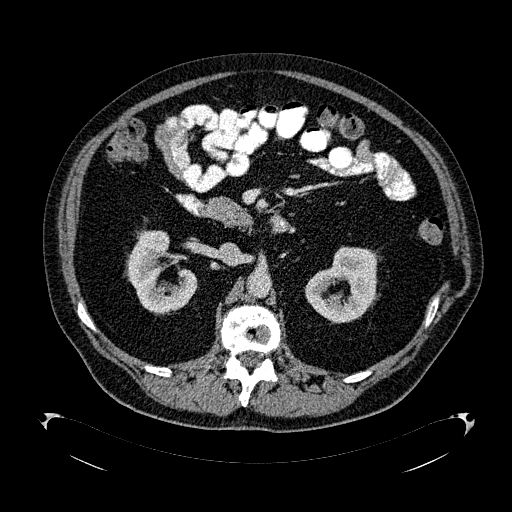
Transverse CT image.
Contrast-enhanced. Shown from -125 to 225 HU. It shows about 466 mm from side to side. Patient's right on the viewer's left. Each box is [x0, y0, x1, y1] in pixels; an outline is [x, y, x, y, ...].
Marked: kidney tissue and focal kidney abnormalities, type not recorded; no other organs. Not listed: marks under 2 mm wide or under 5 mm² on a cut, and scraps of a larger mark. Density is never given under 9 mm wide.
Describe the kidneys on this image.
Right kidney tissue: outline [152, 230, 162, 230, 169, 234, 167, 254, 166, 256, 161, 256, 158, 259, 159, 266, 156, 269, 160, 273, 158, 282, 155, 286, 155, 292, 163, 296, 170, 296, 172, 288, 183, 282, 183, 279, 178, 275, 178, 271, 182, 269, 188, 269, 192, 271, 197, 279, 197, 288, 190, 300, 182, 308, 177, 311, 171, 311, 169, 313, 152, 313, 143, 308, 138, 299, 137, 293, 133, 287, 132, 282, 128, 279, 128, 263, 136, 241, 142, 233]. Left kidney tissue: outline [343, 247, 367, 249, 375, 253, 377, 259, 377, 285, 374, 300, 370, 307, 362, 315, 347, 323, 337, 323, 317, 312, 309, 300, 306, 298, 306, 286, 319, 272, 331, 269, 333, 267, 335, 255, 338, 250].
Right renal focal abnormality, at [167, 312, 178, 315]; seen only at its margin on this cut.
The left kidney shows no marked focal abnormality here.